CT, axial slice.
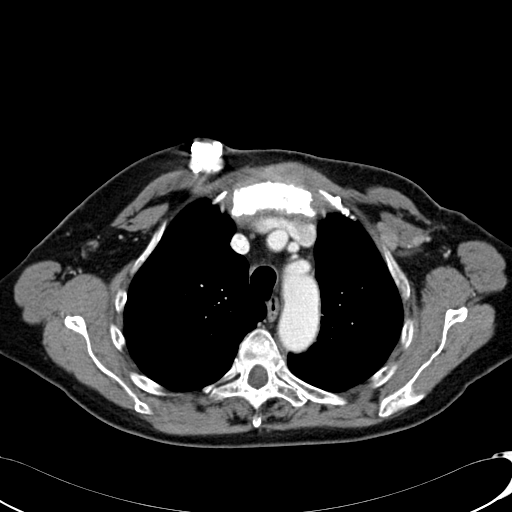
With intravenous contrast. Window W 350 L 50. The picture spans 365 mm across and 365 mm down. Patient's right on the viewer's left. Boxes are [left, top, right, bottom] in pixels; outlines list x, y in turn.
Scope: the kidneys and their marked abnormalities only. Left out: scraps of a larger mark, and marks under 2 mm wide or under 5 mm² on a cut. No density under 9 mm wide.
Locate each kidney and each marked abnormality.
No kidney is on this slice, which lies about 18 cm above the level of the kidneys.